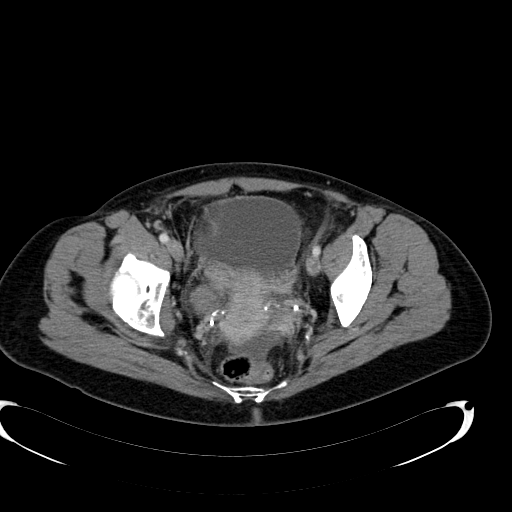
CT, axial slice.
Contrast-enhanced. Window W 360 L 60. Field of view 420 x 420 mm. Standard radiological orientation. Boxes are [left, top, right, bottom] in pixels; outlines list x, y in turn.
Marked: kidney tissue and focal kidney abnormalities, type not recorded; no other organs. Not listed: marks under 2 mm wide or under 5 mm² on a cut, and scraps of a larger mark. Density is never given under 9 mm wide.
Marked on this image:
The slice lies below the level of the kidneys, by roughly 15 cm; no kidney tissue is cut.